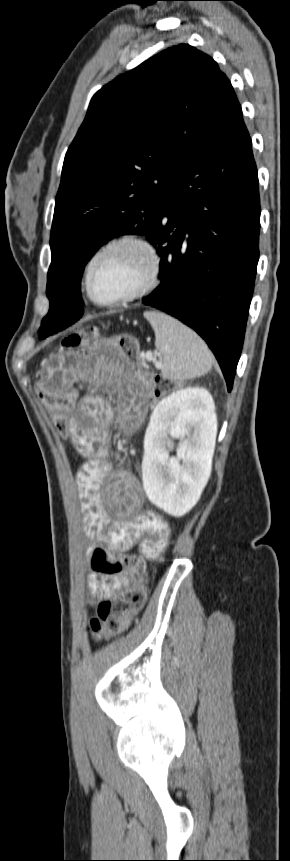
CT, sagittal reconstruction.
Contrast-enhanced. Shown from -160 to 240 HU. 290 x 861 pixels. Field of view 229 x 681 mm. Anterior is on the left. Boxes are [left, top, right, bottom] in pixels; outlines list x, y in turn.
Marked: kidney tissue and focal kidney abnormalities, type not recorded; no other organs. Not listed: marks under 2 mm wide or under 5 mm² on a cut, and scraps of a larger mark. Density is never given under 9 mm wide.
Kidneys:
Left kidney tissue: outline [181, 389, 202, 389, 210, 394, 213, 399, 215, 412, 217, 415, 217, 430, 216, 444, 213, 451, 210, 476, 200, 494, 198, 501, 188, 512, 182, 516, 172, 516, 165, 512, 156, 504, 153, 504, 146, 494, 147, 492, 144, 487, 143, 476, 144, 444, 145, 436, 150, 424, 151, 417, 156, 409, 156, 406, 171, 393, 174, 393].
The left kidney shows no marked lesion here.